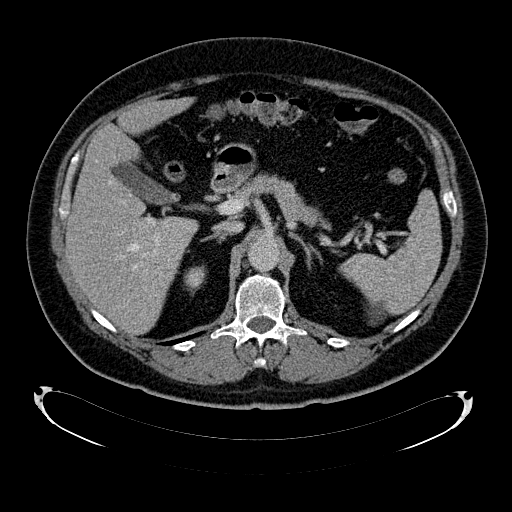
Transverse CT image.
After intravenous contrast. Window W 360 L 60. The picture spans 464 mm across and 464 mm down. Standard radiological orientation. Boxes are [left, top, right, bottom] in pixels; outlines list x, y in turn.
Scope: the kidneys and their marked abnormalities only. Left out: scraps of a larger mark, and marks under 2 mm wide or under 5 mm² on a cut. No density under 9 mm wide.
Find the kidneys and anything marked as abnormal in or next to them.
Right kidney tissue: [184, 267, 207, 290]; the slice crosses its upper pole. On the left, this cut meets only the focal abnormality; it joins the kidney tissue on other slices.
Focal abnormality of the left kidney, 25 by 22 mm, at [364, 299, 388, 326]; average density -5 HU.
No focal abnormality is marked in the right kidney on this image.